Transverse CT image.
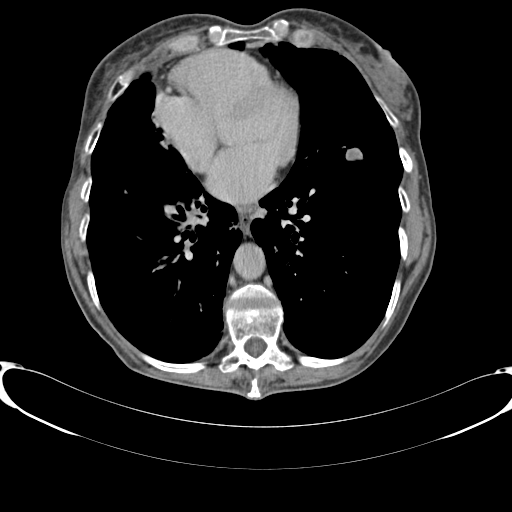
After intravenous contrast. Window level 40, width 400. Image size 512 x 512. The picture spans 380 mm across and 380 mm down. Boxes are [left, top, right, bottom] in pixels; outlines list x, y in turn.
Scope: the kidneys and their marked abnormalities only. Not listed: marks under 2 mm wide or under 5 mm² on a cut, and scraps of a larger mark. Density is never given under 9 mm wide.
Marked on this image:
The slice lies above the level of the kidneys, by about 5 cm; no kidney tissue is cut.